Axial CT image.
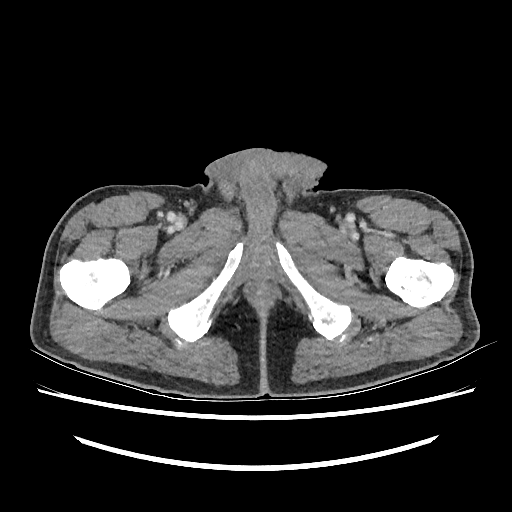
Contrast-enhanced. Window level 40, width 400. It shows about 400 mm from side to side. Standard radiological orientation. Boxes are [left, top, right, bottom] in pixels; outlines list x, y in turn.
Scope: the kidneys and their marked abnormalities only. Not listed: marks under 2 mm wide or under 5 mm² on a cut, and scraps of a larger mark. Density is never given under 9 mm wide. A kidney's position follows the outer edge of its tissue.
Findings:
This slice is about 22 cm below the level of the kidneys and shows no kidney.